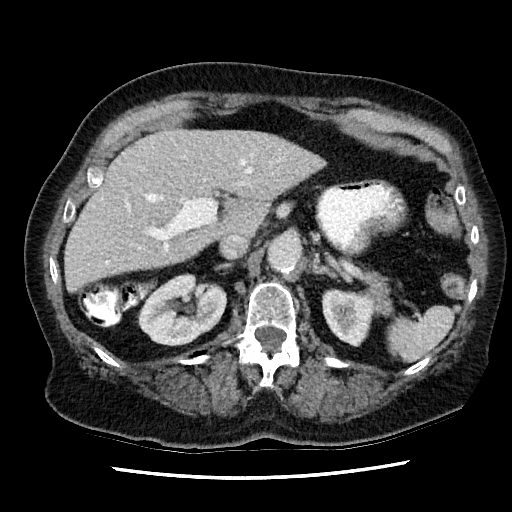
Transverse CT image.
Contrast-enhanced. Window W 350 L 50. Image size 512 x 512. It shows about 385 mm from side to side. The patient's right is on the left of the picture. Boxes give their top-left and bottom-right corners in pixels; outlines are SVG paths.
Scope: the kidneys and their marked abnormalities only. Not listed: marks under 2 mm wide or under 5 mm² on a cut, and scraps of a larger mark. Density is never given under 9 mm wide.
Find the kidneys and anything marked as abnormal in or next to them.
Right kidney tissue: outline M182 275L195 276L196 285L193 292L190 295L184 299L173 301L170 304L172 308L176 311L179 316L189 317L195 315L199 310L201 297L207 288L212 286L219 287L226 293L225 310L220 320L211 330L199 335L192 341L182 345L159 344L152 340L151 336L148 333L144 332L141 329L138 323L140 312L151 295L166 283Z, cut through its mid portion. Left kidney tissue: outline M327 290H340L349 293H360L368 298L370 301L372 318L368 326L367 335L364 340L359 344L360 345L353 346L341 340L330 327L326 314L324 319L323 299L324 293Z; the slice crosses its upper pole.
No focal abnormality is marked in either kidney on this image.